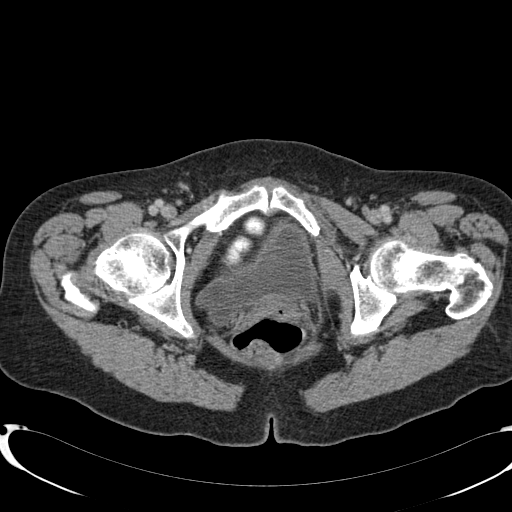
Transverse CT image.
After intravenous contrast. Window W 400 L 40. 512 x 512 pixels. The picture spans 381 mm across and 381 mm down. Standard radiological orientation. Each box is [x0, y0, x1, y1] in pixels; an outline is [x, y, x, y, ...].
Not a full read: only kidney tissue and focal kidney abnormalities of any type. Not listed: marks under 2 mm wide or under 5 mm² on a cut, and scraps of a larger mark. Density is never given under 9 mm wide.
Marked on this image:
The slice lies below the level of the kidneys, by about 17 cm; no kidney tissue is cut.